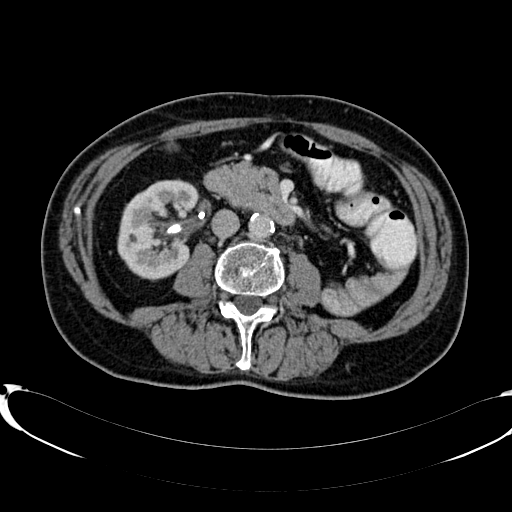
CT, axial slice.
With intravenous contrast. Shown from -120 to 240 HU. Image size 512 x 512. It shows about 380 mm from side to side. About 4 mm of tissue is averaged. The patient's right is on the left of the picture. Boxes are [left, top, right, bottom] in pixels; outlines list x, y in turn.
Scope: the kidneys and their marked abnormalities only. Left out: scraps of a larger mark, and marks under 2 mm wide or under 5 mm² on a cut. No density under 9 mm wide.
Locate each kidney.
Right kidney tissue: [116, 179, 200, 281], cut through its middle third. There is no left kidney.
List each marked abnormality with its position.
0.8 x 0.6 cm lesion of the right kidney, lateral part, at [128, 232, 139, 244].
Lesion of the right kidney, at [148, 197, 153, 203]; seen only at its margin on this cut.